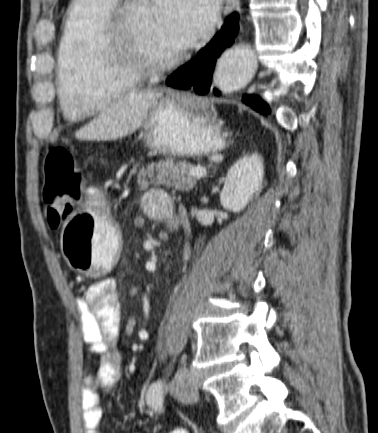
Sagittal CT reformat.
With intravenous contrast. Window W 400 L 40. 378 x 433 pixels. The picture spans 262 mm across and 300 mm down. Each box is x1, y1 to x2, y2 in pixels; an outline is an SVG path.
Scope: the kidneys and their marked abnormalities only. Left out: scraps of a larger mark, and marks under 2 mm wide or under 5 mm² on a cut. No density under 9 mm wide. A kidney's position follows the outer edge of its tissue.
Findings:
Left kidney tissue: x1=219 y1=154 x2=266 y2=214.
The left kidney shows no marked abnormality here.